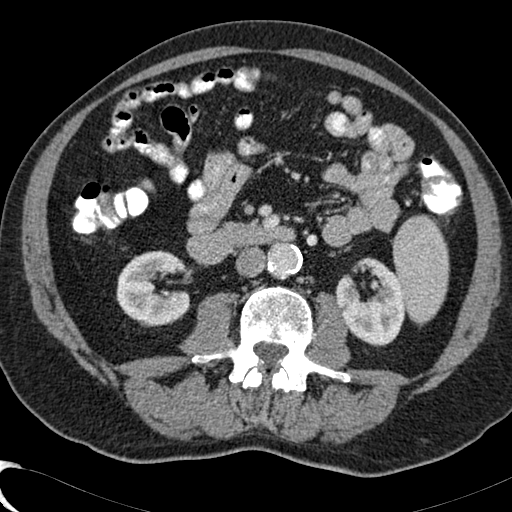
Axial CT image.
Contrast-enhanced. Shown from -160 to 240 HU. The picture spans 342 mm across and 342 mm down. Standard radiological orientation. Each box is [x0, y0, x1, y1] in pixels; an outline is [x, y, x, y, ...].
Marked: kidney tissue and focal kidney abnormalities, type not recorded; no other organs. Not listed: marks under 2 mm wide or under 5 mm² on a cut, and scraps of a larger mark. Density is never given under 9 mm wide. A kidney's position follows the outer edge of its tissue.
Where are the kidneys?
The right renal parenchyma is at [116, 249, 191, 327]. Left kidney [334, 256, 406, 347], cut through its middle third.
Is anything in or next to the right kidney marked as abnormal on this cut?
No. The right kidney shows no marked focal lesion here.
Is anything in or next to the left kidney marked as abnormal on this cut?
Yes. Focal lesion of the left kidney, at [340, 305, 348, 312]; smaller than 5 mm in this plane.